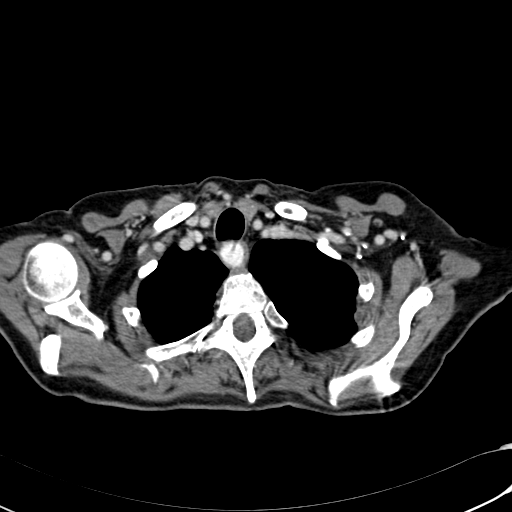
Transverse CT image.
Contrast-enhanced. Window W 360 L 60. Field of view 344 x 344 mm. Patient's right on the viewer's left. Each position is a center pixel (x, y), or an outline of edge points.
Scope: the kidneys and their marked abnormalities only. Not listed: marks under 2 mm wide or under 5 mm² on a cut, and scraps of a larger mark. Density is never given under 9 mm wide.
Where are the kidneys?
No kidney is on this slice, which lies about 21 cm above the level of the kidneys.
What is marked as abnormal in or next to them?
None.